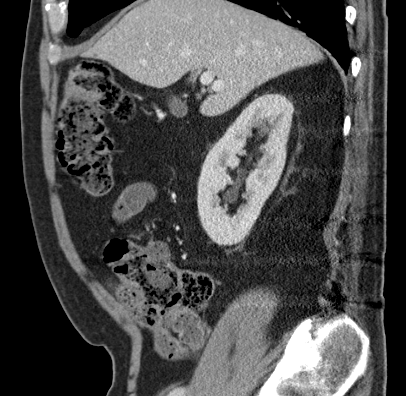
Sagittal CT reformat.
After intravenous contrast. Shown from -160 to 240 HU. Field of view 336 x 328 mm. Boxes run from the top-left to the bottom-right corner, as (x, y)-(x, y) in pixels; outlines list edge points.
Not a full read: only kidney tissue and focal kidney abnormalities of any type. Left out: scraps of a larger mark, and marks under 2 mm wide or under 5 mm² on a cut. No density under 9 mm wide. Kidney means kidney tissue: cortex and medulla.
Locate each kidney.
Right kidney tissue: (195, 90)-(295, 247).
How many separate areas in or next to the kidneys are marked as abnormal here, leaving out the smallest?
None.
No focal lesion is recorded in the right kidney on this cut.